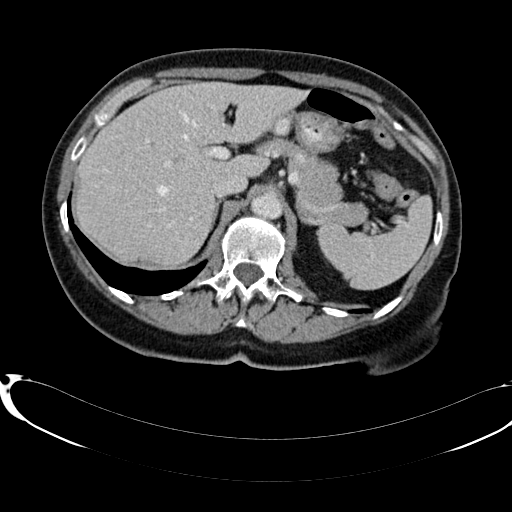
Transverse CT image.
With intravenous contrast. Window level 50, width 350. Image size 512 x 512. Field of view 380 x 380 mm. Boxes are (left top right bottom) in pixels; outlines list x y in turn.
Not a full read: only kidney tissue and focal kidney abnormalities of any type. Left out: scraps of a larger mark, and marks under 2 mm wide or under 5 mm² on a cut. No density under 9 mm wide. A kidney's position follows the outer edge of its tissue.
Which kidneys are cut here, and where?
This slice is less than 3 cm above the level of the kidneys and shows no kidney.
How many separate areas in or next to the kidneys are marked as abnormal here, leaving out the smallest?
None.